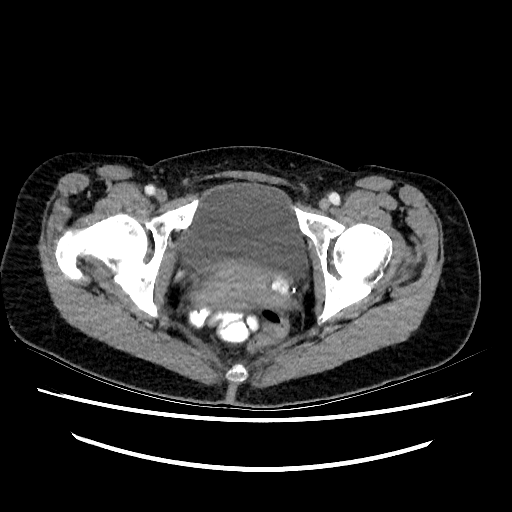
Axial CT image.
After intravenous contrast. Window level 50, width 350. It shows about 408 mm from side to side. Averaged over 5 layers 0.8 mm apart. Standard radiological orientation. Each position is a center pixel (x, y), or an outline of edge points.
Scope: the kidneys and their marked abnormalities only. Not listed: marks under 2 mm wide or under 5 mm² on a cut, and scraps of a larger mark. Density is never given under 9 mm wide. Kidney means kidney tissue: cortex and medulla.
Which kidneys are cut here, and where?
The slice lies below the level of the kidneys, by roughly 19 cm; no kidney tissue is cut.
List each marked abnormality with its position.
None.